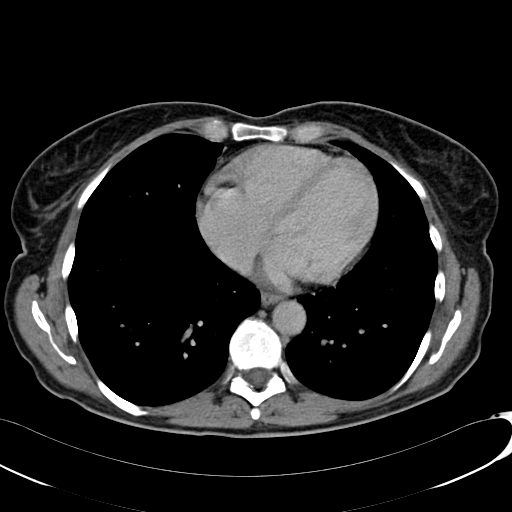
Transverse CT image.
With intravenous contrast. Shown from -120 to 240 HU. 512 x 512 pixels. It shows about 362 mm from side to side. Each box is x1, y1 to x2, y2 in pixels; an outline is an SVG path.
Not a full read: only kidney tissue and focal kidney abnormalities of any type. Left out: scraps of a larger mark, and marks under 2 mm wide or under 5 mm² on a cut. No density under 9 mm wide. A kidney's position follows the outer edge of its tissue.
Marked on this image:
This slice is roughly 6 cm above the level of the kidneys and shows no kidney.